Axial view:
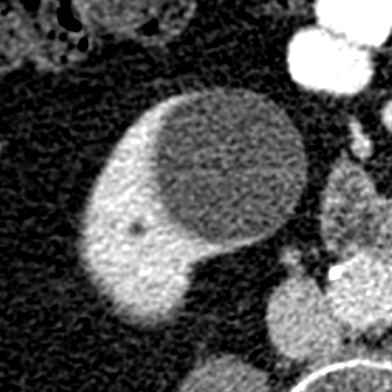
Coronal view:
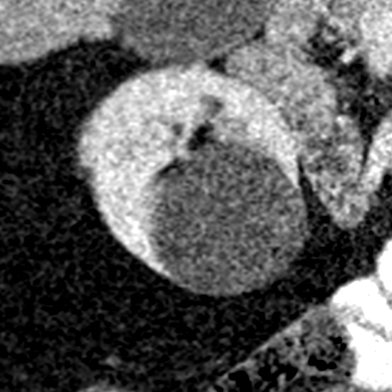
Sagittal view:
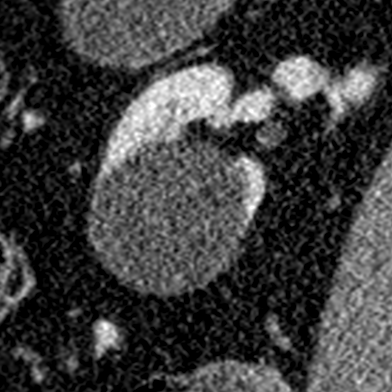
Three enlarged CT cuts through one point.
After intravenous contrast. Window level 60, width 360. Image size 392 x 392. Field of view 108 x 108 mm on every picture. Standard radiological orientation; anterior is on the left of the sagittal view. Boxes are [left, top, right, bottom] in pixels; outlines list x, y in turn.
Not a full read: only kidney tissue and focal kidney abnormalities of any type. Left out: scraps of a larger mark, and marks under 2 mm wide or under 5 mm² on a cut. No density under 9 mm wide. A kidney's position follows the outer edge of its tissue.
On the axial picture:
Right kidney tissue: outline [183, 92, 190, 92, 191, 98, 179, 104, 171, 112, 152, 138, 152, 181, 155, 185, 155, 191, 174, 222, 183, 232, 205, 241, 237, 242, 238, 248, 207, 255, 192, 263, 186, 272, 183, 290, 177, 303, 167, 313, 151, 316, 122, 304, 97, 280, 86, 257, 84, 244, 85, 216, 92, 198, 121, 143, 142, 118, 158, 105].
Abnormality of the right kidney, anteromedial part, 44 by 42 mm, outline [204, 92, 234, 92, 268, 101, 287, 115, 304, 144, 304, 184, 298, 199, 276, 225, 260, 236, 247, 241, 238, 243, 209, 242, 183, 233, 166, 211, 155, 192, 152, 182, 152, 137, 159, 129, 163, 119, 168, 116, 174, 107, 187, 98]; mean about 10 HU, near water density, hypodense to the adjacent parenchyma (170 HU).
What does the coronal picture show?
Right kidney tissue: outline [175, 68, 199, 68, 240, 80, 260, 94, 275, 109, 281, 119, 289, 126, 296, 142, 301, 196, 296, 197, 275, 163, 236, 146, 219, 117, 213, 112, 208, 111, 186, 137, 187, 140, 195, 146, 195, 150, 172, 168, 156, 191, 152, 204, 152, 247, 158, 263, 152, 266, 115, 235, 108, 219, 101, 210, 97, 194, 92, 186, 90, 171, 83, 158, 82, 141, 97, 113, 126, 87, 151, 74].
- The right kidney has an abnormality of 6 by 3 mm, lateral part, at [76, 162, 92, 187].
- Abnormality of the right kidney, medial part, 44 by 43 mm, outline [202, 143, 233, 144, 275, 162, 304, 205, 304, 241, 302, 244, 279, 272, 236, 295, 200, 294, 166, 274, 155, 259, 152, 250, 151, 207, 156, 189, 174, 164].
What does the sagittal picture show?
Right kidney tissue: in two parts, outline [209, 64, 222, 66, 227, 71, 231, 94, 229, 101, 231, 111, 223, 116, 208, 114, 183, 114, 179, 116, 166, 131, 161, 145, 124, 164, 110, 177, 101, 190, 96, 191, 95, 179, 110, 141, 145, 93, 162, 79, 178, 71] and [226, 151, 266, 231].
- 45 by 39 mm abnormality of the right kidney, outline [166, 143, 208, 143, 225, 151, 245, 188, 245, 213, 233, 243, 220, 267, 207, 280, 184, 295, 150, 295, 145, 293, 120, 276, 104, 259, 92, 240, 92, 212, 102, 186, 124, 163, 145, 151].
Axial [150, 90, 306, 245], coronal [149, 141, 306, 297] and sagittal [90, 141, 247, 297] show the same abnormality: right kidney, 42 x 42 x 42 mm (transverse x AP x craniocaudal).